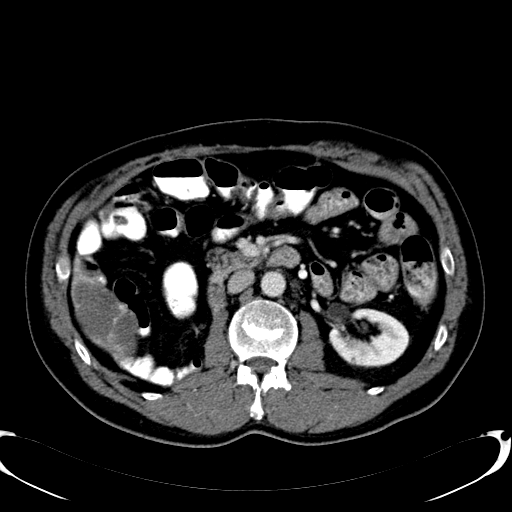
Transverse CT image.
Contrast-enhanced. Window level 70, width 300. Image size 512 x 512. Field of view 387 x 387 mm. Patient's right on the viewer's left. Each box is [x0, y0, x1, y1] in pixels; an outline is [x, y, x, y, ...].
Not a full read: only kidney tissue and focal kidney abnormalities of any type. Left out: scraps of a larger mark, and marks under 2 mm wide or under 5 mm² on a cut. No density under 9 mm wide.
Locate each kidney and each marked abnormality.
The right renal fossa holds no kidney. Left kidney [327, 307, 411, 368].
Focal lesion of the left kidney, at [350, 357, 356, 362]; smaller than 5 mm in this plane.